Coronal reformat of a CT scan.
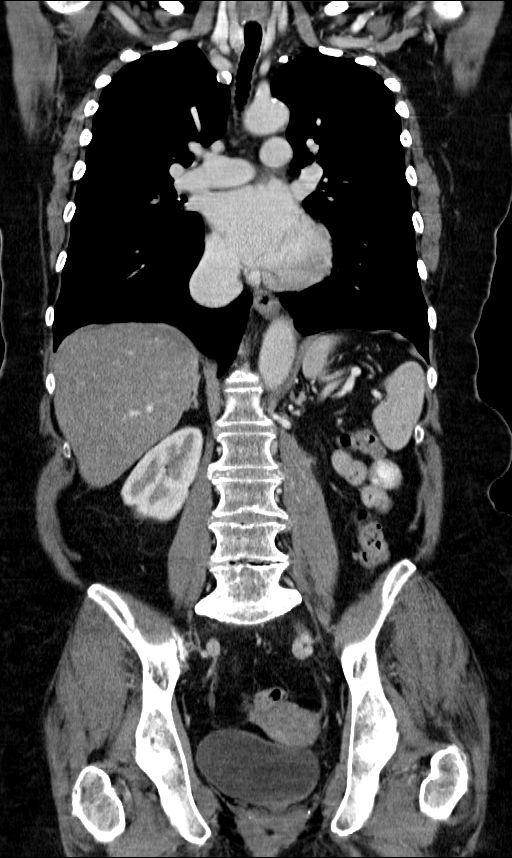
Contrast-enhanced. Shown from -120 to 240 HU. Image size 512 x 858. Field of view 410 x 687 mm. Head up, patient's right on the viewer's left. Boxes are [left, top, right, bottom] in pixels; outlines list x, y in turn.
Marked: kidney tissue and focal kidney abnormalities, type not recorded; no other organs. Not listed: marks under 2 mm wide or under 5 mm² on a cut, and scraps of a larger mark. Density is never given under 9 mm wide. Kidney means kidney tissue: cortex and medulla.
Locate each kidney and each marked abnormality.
The right renal parenchyma is at [121, 423, 203, 520]. The left kidney is not seen on this cut.
No focal abnormality is marked in the right kidney on this image.